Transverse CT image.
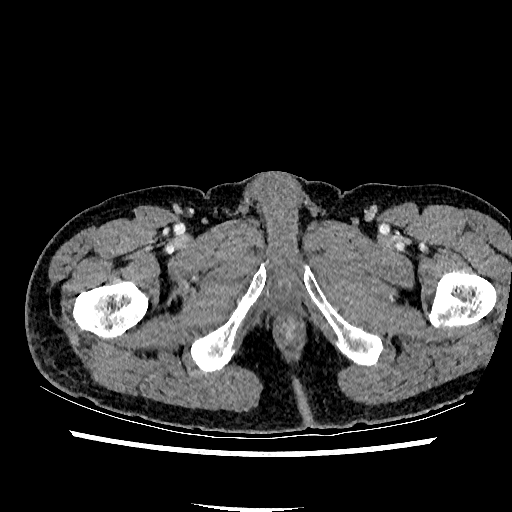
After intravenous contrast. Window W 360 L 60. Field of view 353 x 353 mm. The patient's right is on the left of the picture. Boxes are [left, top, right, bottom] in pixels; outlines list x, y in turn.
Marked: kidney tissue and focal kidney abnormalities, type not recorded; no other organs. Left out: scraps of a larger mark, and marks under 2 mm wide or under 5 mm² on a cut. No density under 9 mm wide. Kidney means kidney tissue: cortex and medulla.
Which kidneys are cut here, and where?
The slice lies below the level of the kidneys, by about 23 cm; no kidney tissue is cut.
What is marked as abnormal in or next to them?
None.